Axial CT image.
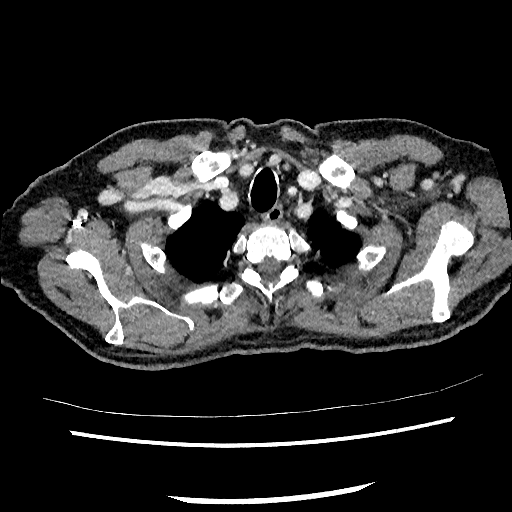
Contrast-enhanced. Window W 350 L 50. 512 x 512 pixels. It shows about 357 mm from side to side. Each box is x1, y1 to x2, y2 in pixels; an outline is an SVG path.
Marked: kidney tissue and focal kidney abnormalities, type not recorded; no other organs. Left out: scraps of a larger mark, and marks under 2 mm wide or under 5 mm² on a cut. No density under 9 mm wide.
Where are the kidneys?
No kidney is on this slice, which lies roughly 24 cm above the level of the kidneys.
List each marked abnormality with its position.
None.